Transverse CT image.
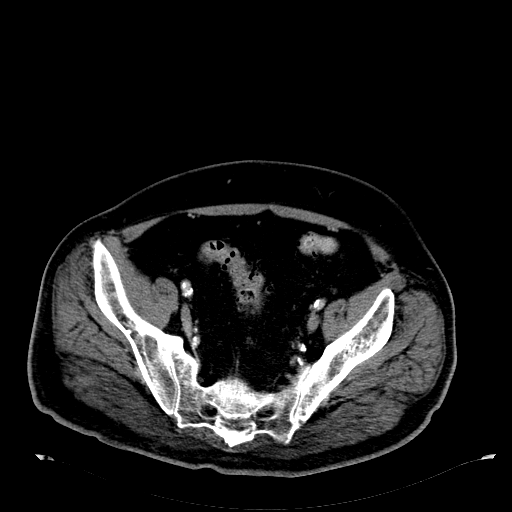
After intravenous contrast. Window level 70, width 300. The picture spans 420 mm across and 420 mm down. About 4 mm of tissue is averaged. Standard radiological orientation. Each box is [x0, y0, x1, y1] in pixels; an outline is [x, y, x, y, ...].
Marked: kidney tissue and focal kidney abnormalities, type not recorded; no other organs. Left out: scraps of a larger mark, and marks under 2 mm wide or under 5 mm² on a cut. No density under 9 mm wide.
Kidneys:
The slice lies below the level of the kidneys, by about 13 cm; no kidney tissue is cut.